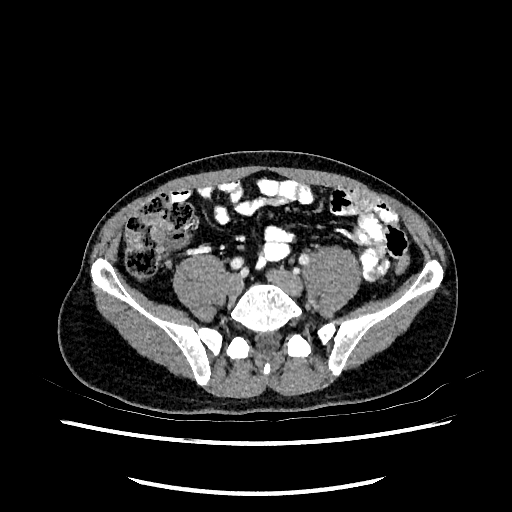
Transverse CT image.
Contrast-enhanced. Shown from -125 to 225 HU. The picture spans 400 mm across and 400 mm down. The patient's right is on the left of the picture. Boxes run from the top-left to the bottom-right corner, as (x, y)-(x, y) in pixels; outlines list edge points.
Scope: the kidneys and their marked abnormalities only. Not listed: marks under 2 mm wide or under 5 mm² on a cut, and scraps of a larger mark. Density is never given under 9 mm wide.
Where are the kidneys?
The slice lies below the level of the kidneys, by roughly 6 cm; no kidney tissue is cut.
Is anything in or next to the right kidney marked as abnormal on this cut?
No.
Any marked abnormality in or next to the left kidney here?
No.